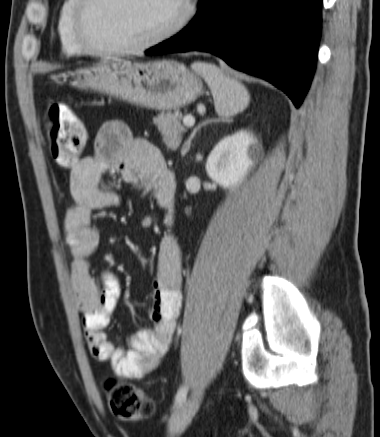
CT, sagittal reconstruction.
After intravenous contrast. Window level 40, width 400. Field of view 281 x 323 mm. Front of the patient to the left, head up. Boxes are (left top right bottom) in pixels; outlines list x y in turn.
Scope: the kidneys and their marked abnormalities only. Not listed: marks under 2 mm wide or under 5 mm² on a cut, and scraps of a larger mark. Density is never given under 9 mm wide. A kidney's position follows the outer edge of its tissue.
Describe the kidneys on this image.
Left kidney tissue: outline (238 132 245 132 256 143 252 144 248 150 248 156 254 163 241 182 237 186 227 190 219 186 208 176 206 163 209 154 221 140).
Focal lesion of the left kidney, posterior part, 13 by 13 mm, at (246 143 266 161); about 20 HU inside, hypodense to the adjacent parenchyma (150 HU).